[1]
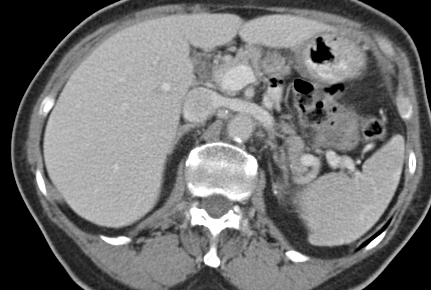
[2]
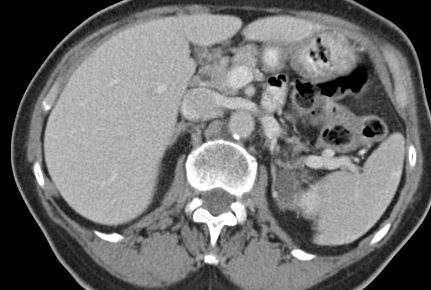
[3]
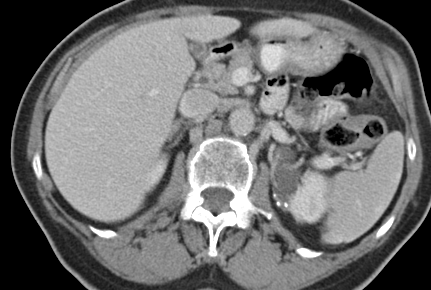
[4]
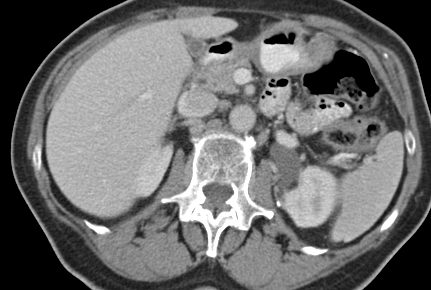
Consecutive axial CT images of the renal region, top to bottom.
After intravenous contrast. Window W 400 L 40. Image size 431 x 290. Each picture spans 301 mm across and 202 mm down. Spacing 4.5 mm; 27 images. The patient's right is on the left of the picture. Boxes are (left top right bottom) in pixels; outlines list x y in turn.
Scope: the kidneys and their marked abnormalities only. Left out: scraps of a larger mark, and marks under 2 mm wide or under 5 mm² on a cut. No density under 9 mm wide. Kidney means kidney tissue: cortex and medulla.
The left kidney comes into view on image 2. Right kidney: first seen on image 3. On image 3, right kidney (142 152 169 193) and left kidney (285 171 329 225). No abnormality is marked on images 1 to 4.
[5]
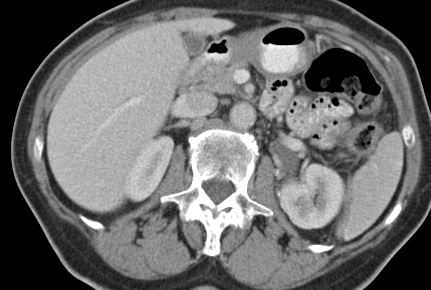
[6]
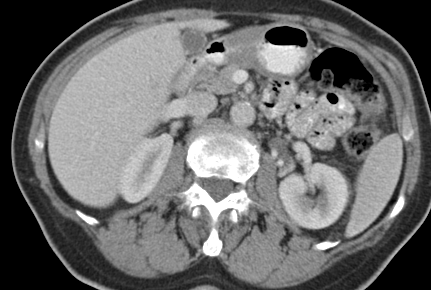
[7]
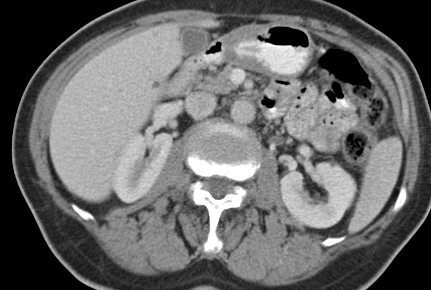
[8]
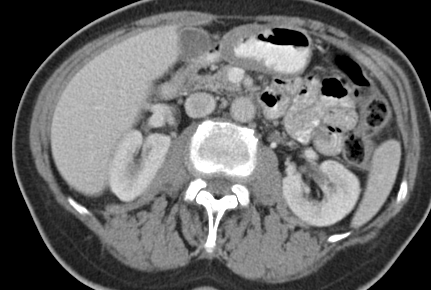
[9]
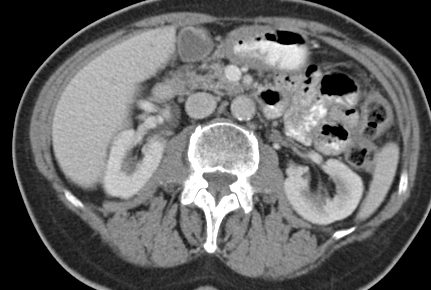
On image 6, right kidney (116 132 175 205) and left kidney (278 161 351 231). Left renal abnormality, seen on image 7, (329 161 336 169); smaller than 5 mm in this plane.
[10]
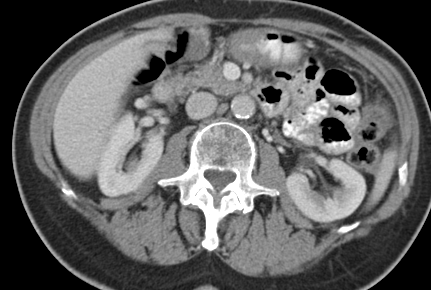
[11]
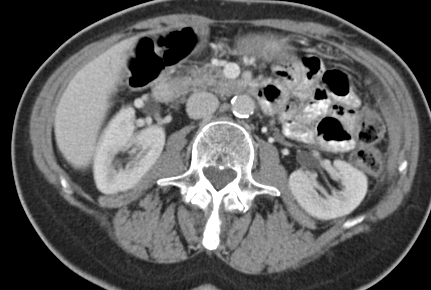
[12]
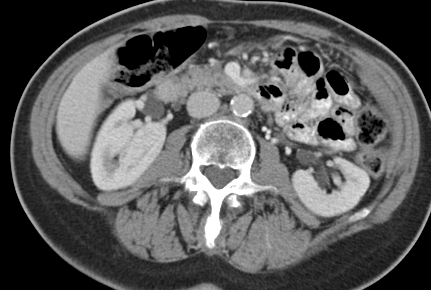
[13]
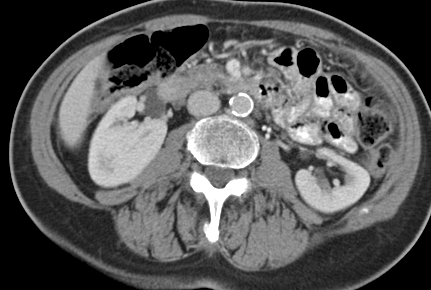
Image 10: right kidney (96 110 166 198) and left kidney (287 158 368 225). No abnormality is marked on images 10 to 13.
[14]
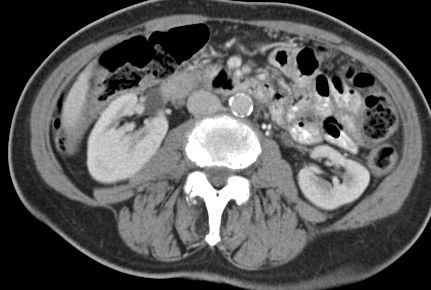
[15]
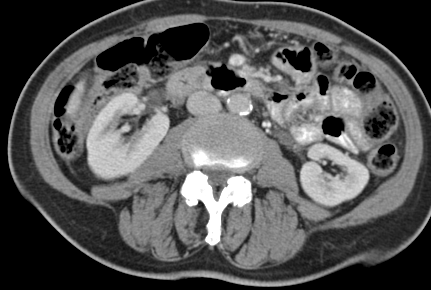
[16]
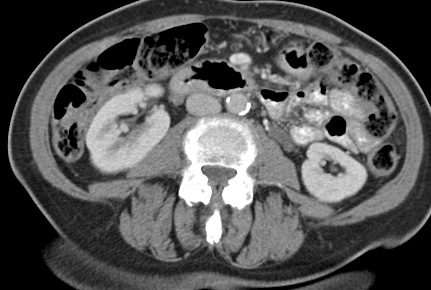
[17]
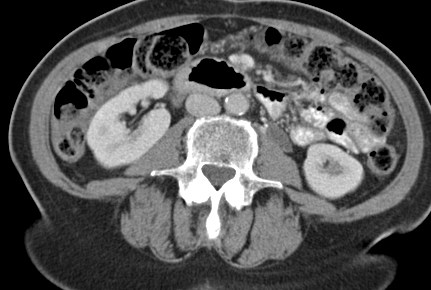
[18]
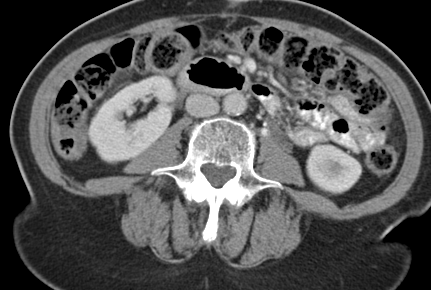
On image 17, right kidney (84 78 172 170) and left kidney (301 141 365 200). No abnormality is marked on images 14 to 18.
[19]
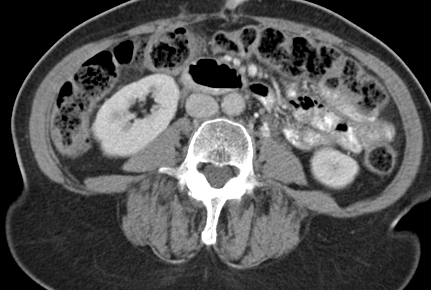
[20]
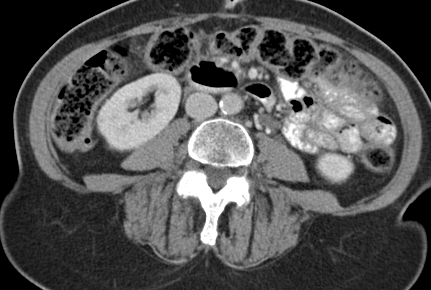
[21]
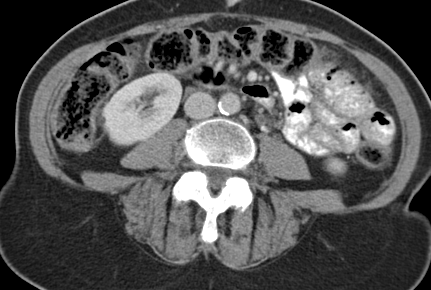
On image 21, right kidney (101 70 184 147) and left kidney (323 156 348 177). The right kidney has an abnormality of 6 x 5 mm, lateral part, at the junction of the lower third and middle third, on image 21 at (98 115 107 126). The left kidney ends on image 21.
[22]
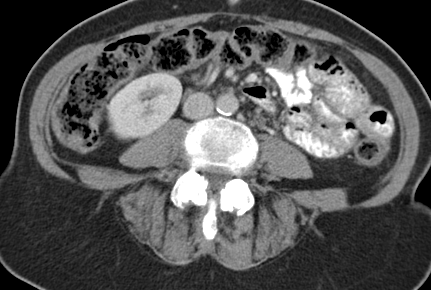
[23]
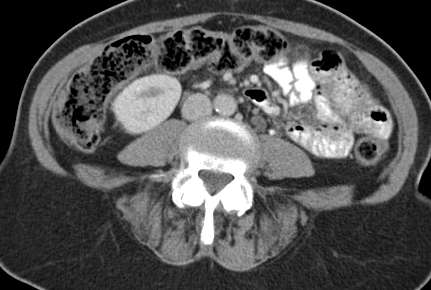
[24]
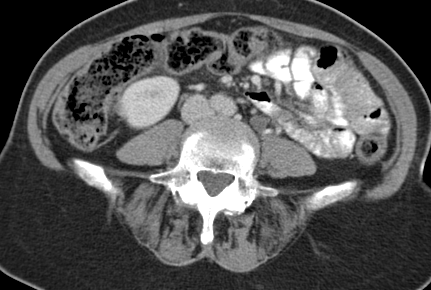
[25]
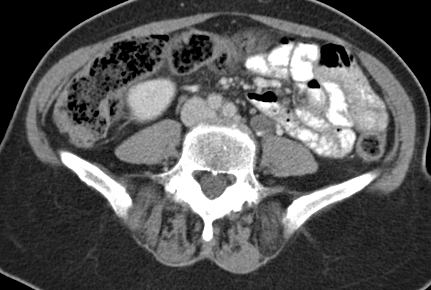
Image 25: right kidney (127 77 177 123).
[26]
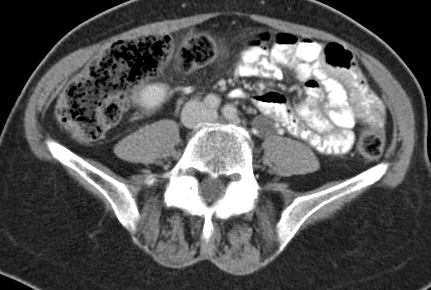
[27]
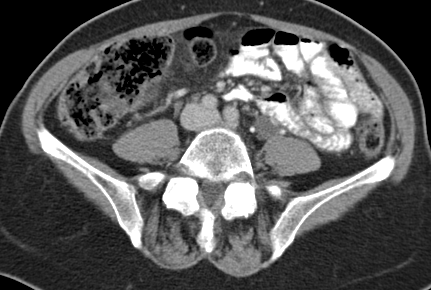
No abnormality is marked on images 26 to 27. The right kidney ends on image 26.
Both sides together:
Right kidney: about 13 cm long, about 160 mL of kidney tissue, one marked abnormality.
Left kidney: about 10 cm long, about 100 mL of kidney tissue, one marked abnormality.